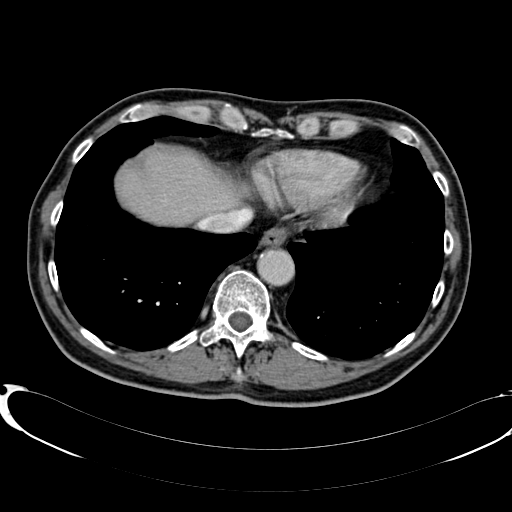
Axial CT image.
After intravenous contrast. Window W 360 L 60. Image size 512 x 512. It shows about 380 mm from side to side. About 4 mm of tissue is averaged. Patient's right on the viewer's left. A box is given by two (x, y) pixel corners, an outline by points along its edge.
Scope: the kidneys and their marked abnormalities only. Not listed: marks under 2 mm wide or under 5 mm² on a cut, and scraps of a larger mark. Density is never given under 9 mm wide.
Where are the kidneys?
No kidney is on this slice, which lies roughly 9 cm above the level of the kidney.
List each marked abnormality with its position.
None.